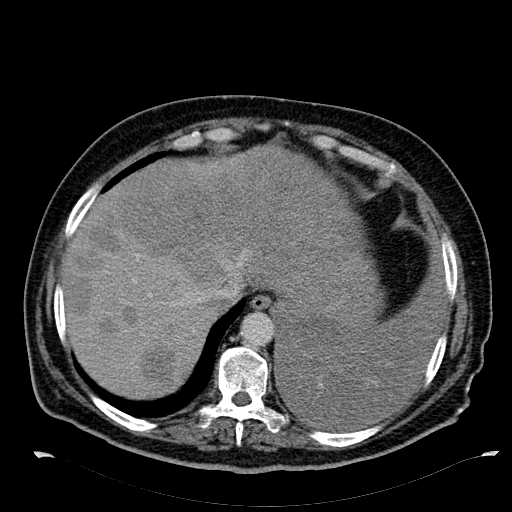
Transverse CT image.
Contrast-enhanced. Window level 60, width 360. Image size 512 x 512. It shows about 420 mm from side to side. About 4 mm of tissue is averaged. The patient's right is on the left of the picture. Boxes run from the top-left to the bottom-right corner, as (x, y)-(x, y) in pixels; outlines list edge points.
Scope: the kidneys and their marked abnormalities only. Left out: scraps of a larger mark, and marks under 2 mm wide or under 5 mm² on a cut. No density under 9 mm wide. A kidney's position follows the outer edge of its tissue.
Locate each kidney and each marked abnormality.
No kidney is on this slice, which lies about 7 cm above the level of the kidneys.